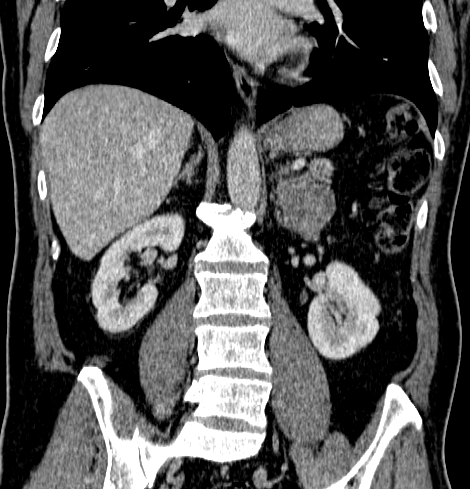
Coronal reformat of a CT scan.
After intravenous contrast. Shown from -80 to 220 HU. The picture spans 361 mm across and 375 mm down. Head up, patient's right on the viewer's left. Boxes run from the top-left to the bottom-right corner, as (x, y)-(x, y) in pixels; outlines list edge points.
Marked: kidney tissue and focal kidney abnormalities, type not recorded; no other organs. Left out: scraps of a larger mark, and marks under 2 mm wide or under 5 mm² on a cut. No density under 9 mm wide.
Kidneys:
The right renal parenchyma is at (89, 213)-(184, 336). Left kidney tissue: (306, 260)-(381, 364).
No focal lesion is recorded in either kidney on this cut.